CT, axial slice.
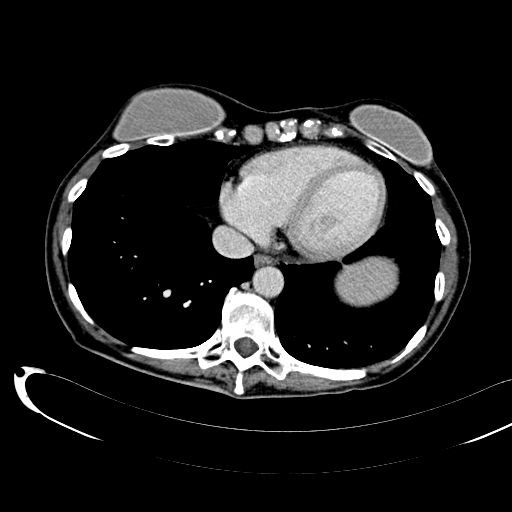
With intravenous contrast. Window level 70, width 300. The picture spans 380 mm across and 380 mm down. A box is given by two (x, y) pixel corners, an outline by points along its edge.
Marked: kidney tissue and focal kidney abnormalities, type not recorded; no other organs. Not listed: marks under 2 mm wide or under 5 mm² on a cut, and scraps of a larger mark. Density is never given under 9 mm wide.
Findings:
The slice lies above the level of the kidneys, by about 4 cm; no kidney tissue is cut.